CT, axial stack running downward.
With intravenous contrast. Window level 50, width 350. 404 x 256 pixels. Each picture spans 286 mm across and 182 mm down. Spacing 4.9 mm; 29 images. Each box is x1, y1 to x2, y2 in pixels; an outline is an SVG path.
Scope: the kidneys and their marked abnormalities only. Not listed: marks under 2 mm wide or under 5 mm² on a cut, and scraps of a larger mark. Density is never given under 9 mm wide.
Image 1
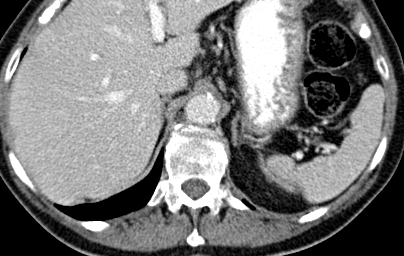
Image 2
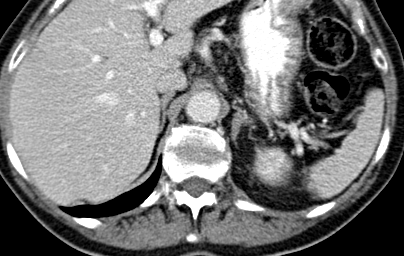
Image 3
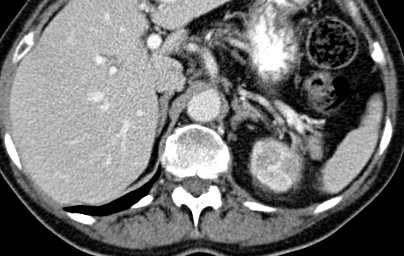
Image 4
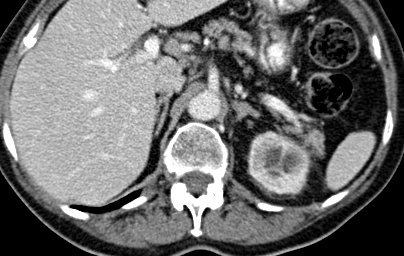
The left kidney comes into view on image 2. Image 2: left kidney x1=252 y1=146 x2=290 y2=186. No lesion is marked on images 1 to 4.
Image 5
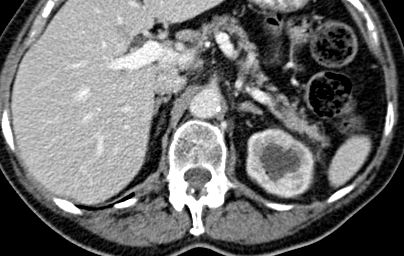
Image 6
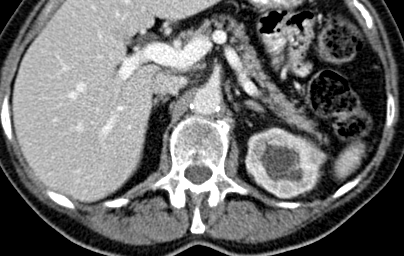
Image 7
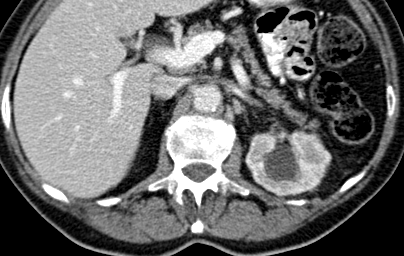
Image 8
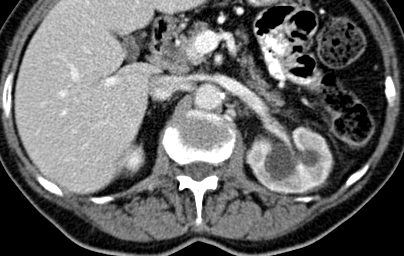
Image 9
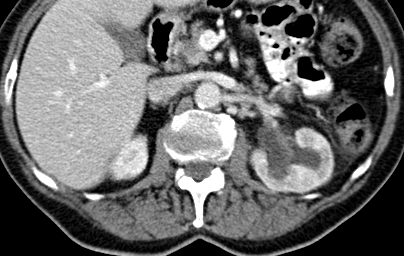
Right kidney: first seen on image 8. On image 5, left kidney x1=245 y1=127 x2=317 y2=198.
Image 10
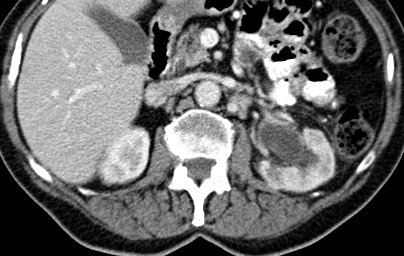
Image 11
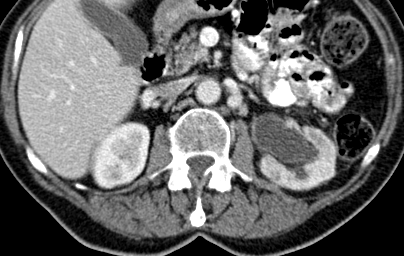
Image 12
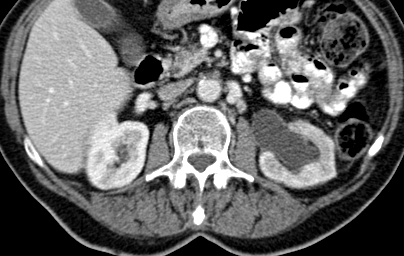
Image 12: right kidney x1=84 y1=112 x2=151 y2=192 and left kidney x1=258 y1=119 x2=338 y2=191. Images 10 to 12: no lesion recorded.
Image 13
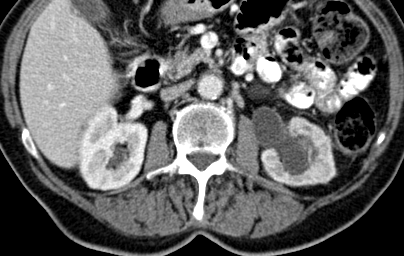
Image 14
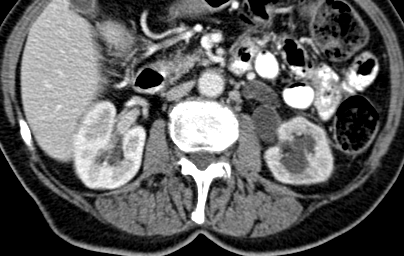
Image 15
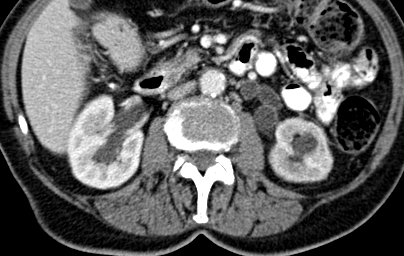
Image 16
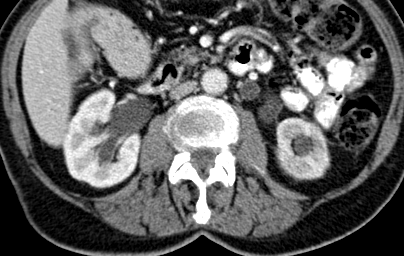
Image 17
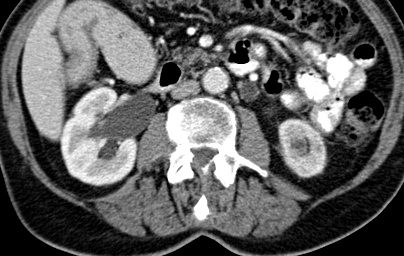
On image 15, right kidney x1=66 y1=93 x2=145 y2=192 and left kidney x1=267 y1=116 x2=335 y2=185. 6 x 5 mm lesion of the right kidney, at the junction of the interpolar region and upper pole, on images 13 to 14, widest on image 14 at x1=97 y1=148 x2=107 y2=157.
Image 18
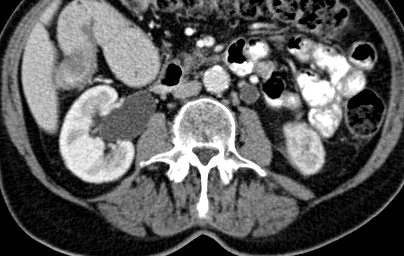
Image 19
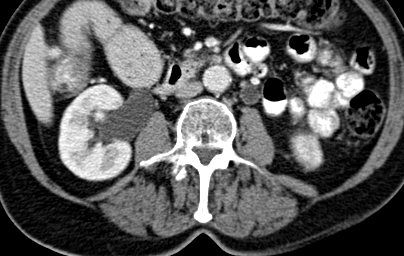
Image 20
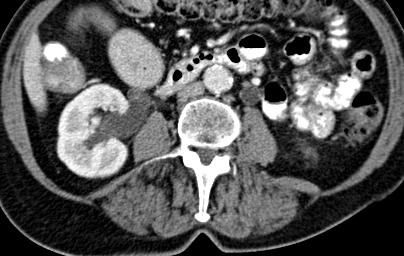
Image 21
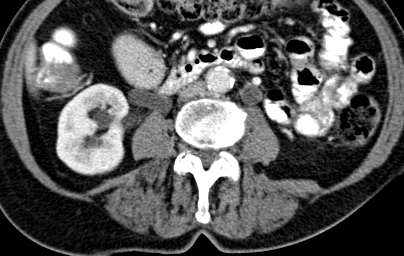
On image 18, right kidney x1=57 y1=83 x2=136 y2=185 and left kidney x1=282 y1=120 x2=327 y2=176. No lesion is marked on images 18 to 21. The left kidney ends on image 19.
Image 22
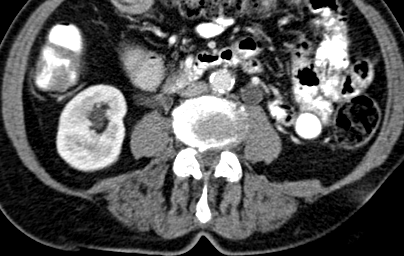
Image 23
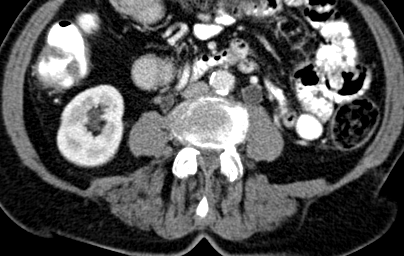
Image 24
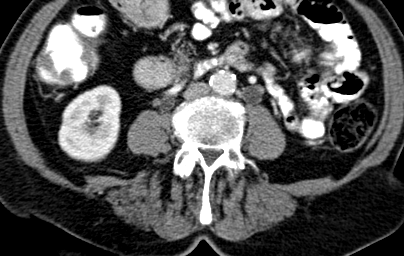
On image 24, right kidney x1=57 y1=84 x2=123 y2=164. Images 22 to 24: no lesion recorded.
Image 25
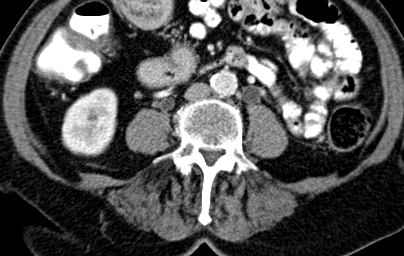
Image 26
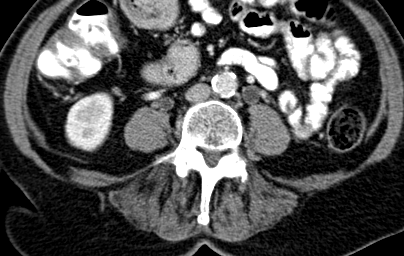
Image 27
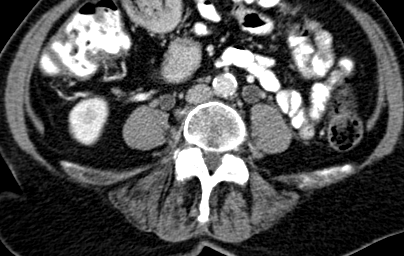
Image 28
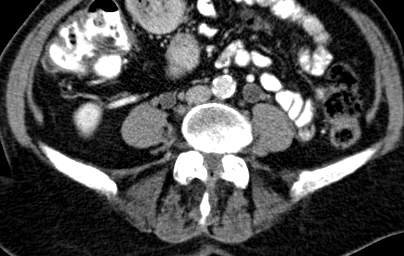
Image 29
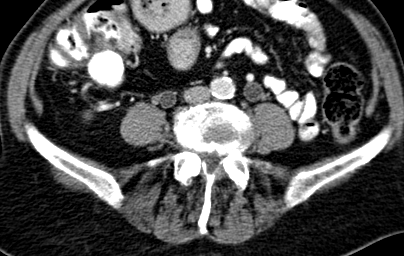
No lesion is marked on images 25 to 29. The right kidney ends on image 28.
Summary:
The right kidney measures about 11.5 cm from pole to pole (tissue volume about 160 mL), with one marked lesion seen on these images.
Left kidney: about 10 cm long, about 110 mL of kidney tissue, no marked lesions.